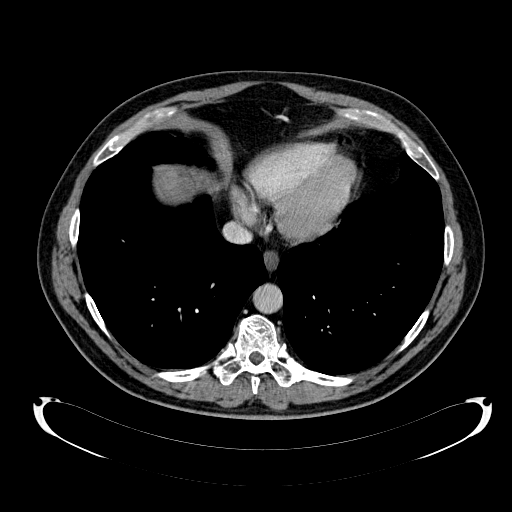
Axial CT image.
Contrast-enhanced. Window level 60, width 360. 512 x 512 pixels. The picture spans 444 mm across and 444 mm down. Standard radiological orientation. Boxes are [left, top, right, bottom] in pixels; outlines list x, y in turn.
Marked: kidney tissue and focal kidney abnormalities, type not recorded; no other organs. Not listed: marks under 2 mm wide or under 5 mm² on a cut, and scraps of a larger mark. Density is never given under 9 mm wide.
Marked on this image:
This slice is roughly 9 cm above the level of the kidneys and shows no kidney.